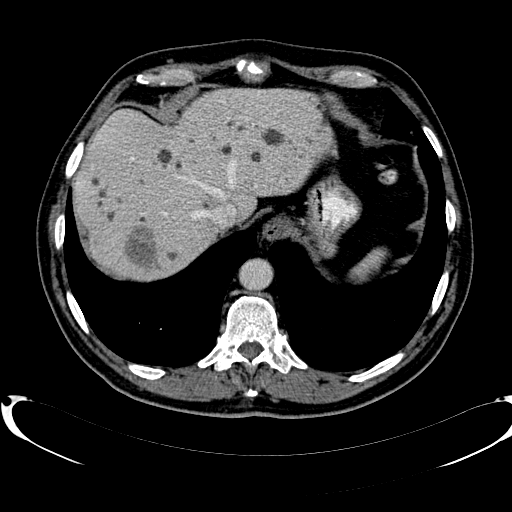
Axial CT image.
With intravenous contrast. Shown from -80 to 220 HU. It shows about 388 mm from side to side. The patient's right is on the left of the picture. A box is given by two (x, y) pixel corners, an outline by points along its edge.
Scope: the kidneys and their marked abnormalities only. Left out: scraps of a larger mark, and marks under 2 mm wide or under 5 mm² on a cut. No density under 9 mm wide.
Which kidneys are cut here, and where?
The slice lies above the level of the kidneys, by about 6 cm; no kidney tissue is cut.
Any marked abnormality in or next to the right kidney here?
No.
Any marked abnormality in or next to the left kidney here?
No.